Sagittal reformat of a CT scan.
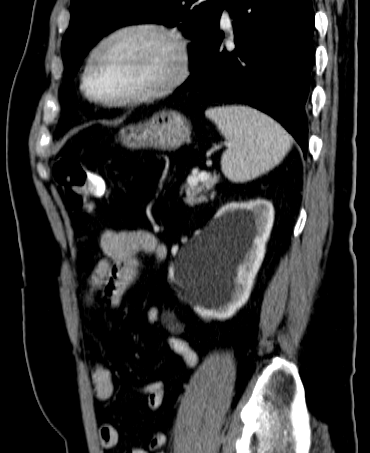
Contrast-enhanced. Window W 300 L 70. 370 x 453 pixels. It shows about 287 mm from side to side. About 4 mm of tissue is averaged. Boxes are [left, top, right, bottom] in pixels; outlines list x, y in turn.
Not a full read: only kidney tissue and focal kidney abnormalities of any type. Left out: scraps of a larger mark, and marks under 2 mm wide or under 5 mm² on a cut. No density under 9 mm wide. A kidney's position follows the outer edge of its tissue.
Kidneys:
Left kidney tissue: [192, 197, 276, 322].
The left kidney shows no marked focal abnormality here.